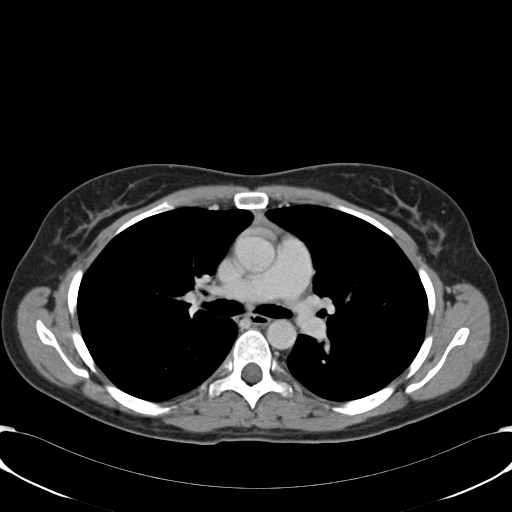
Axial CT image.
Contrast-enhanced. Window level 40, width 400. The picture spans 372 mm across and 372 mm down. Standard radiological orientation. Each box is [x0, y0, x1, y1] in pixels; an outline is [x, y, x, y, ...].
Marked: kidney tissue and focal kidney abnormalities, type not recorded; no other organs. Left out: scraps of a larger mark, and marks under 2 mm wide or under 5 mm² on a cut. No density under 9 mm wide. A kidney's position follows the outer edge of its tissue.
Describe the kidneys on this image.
This slice is about 12 cm above the level of the kidneys and shows no kidney.